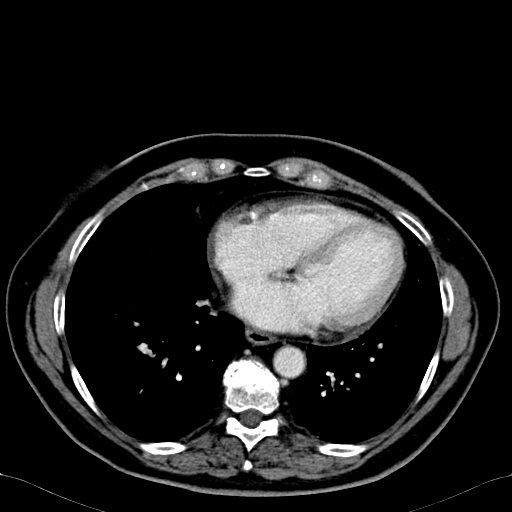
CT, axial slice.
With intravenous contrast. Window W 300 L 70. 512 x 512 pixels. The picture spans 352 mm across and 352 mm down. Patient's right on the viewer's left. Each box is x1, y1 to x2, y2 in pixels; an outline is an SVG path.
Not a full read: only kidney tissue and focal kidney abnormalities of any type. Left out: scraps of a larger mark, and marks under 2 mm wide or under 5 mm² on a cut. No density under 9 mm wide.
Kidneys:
The slice lies above the level of the kidney, by roughly 9 cm; no kidney tissue is cut.